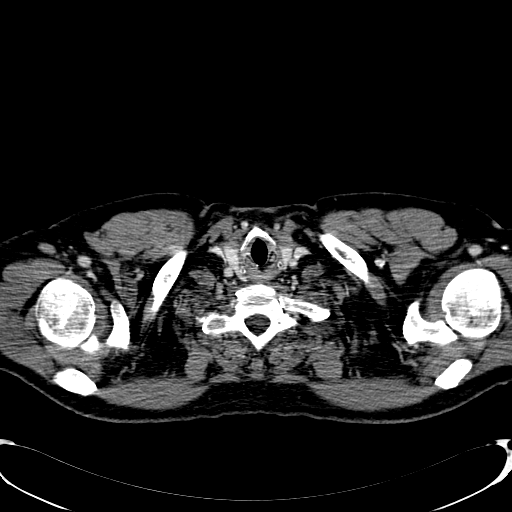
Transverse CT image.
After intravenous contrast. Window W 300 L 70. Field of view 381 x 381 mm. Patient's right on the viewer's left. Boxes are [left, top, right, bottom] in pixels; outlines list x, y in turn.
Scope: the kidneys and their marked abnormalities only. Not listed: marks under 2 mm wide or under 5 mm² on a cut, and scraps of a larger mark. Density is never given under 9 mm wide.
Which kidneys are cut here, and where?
This slice is about 30 cm above the level of the kidneys and shows no kidney.
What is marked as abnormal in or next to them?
None.